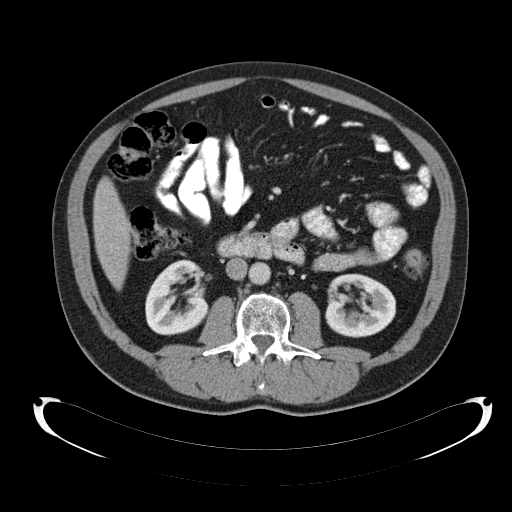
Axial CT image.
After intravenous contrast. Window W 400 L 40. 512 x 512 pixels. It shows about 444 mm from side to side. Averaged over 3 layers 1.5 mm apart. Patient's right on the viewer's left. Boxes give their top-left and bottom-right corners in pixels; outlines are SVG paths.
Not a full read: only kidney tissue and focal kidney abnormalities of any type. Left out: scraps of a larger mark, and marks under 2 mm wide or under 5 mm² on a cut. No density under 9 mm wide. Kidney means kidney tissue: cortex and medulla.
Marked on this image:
The right renal parenchyma is at x1=143 y1=258 x2=210 y2=337; the slice crosses its interpolar region. Left kidney x1=324 y1=272 x2=398 y2=339.
No focal lesion is recorded in either kidney on this cut.